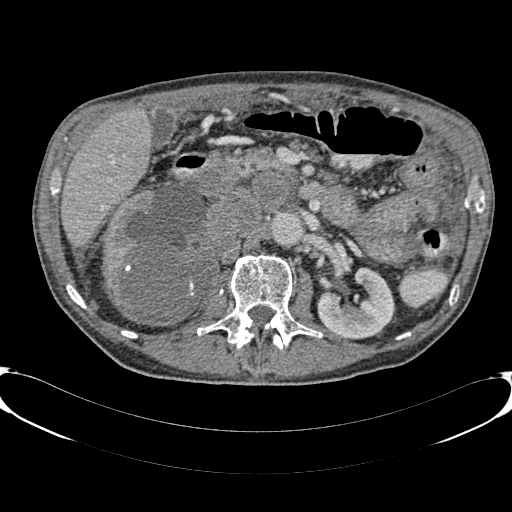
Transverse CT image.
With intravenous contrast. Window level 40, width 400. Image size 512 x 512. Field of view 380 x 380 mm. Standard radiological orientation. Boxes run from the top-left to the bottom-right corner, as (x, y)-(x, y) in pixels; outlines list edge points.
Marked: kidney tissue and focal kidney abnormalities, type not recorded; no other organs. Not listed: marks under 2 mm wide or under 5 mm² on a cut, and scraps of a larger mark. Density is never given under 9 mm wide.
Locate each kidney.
Right kidney tissue: outline (146, 189) (154, 190) (154, 201) (149, 209) (137, 214) (129, 222) (127, 227) (127, 235) (130, 239) (138, 241) (123, 257) (118, 267) (117, 273) (118, 291) (131, 313) (144, 322) (140, 323) (139, 320) (138, 321) (124, 315) (116, 306) (109, 292) (104, 273) (104, 234) (109, 227) (109, 222) (113, 214) (116, 212) (121, 203) (132, 195) (138, 193) (141, 190). The left renal parenchyma is at (316, 266)-(397, 342), cut through its interpolar region.
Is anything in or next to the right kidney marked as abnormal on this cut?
Yes. Focal abnormality of the right kidney, 77 by 66 mm, outline (195, 233) (203, 239) (208, 247) (212, 264) (211, 284) (208, 292) (199, 305) (187, 317) (175, 324) (149, 323) (142, 321) (132, 315) (118, 292) (117, 288) (118, 266) (123, 256) (136, 242) (151, 237) (161, 238) (181, 251) (185, 248) (187, 240); average density 30 HU, darker than the nearby kidney tissue (about 60 HU), partly over 300 HU.
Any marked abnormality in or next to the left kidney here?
None to list on this cut.